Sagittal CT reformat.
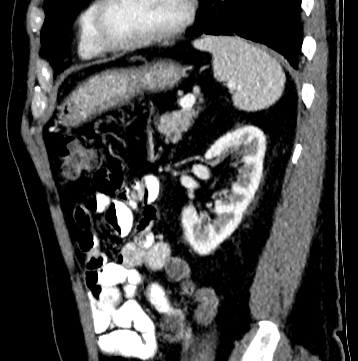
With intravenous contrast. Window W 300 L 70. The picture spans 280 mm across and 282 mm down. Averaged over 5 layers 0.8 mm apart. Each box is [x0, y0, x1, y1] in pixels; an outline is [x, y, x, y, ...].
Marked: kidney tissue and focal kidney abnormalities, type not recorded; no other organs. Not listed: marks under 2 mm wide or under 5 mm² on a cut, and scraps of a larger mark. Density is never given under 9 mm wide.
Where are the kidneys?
Left kidney tissue: outline [246, 125, 251, 125, 260, 129, 265, 135, 266, 149, 263, 160, 262, 180, 256, 191, 254, 199, 250, 203, 236, 230, 214, 251, 207, 255, 199, 255, 192, 250, 184, 239, 184, 232, 181, 224, 182, 210, 186, 206, 193, 207, 195, 213, 201, 215, 206, 222, 208, 220, 212, 220, 215, 217, 215, 203, 223, 199, 231, 191, 232, 184, 235, 182, 238, 171, 242, 165, 242, 156, 239, 153, 230, 151, 220, 158, 207, 160, 205, 159, 205, 154, 210, 146, 222, 135].
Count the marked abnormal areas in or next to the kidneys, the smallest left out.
None.
No focal abnormality is marked in the left kidney on this image.